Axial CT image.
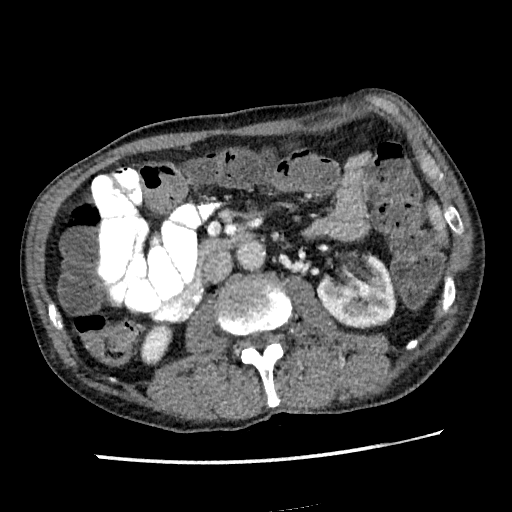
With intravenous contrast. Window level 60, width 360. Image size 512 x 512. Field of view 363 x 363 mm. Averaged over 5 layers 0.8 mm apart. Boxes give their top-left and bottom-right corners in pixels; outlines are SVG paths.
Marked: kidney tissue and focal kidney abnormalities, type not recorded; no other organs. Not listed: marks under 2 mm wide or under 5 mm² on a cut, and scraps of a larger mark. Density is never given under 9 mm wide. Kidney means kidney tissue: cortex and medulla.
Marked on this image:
Right kidney tissue: x1=140 y1=322 x2=175 y2=367, cut through its lower pole. The left renal parenchyma is at x1=315 y1=255 x2=397 y2=329, cut through its mid portion.
No focal abnormality is marked in either kidney on this image.